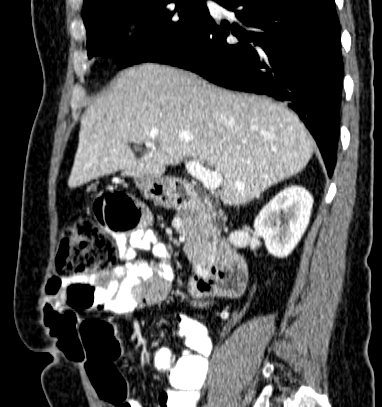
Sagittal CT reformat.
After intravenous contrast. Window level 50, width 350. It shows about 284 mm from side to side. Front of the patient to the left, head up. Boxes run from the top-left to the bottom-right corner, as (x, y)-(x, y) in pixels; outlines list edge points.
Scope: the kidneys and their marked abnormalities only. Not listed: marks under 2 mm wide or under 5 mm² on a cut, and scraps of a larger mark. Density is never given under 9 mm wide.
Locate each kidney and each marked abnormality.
Right kidney tissue: (252, 183)-(314, 260).
No focal abnormality is recorded in the right kidney on this cut.